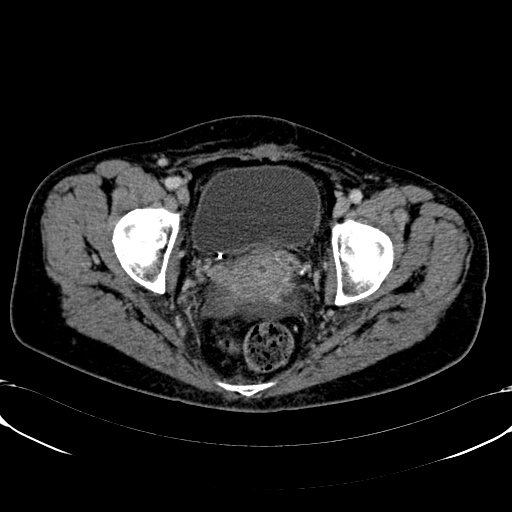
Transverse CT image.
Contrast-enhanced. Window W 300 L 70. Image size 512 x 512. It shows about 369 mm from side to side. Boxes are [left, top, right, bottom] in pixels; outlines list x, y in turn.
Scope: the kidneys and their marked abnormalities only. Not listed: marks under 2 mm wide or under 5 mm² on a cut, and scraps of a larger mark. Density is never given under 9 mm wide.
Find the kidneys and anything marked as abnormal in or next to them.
The slice lies below the level of the kidneys, by about 14 cm; no kidney tissue is cut.